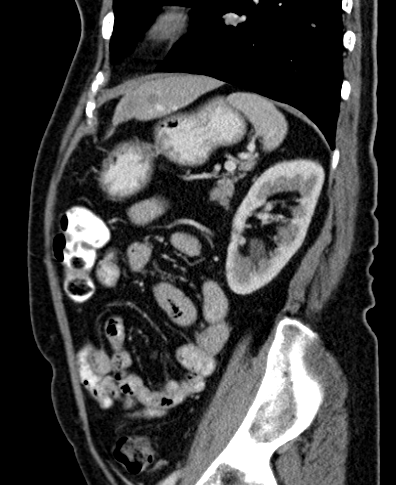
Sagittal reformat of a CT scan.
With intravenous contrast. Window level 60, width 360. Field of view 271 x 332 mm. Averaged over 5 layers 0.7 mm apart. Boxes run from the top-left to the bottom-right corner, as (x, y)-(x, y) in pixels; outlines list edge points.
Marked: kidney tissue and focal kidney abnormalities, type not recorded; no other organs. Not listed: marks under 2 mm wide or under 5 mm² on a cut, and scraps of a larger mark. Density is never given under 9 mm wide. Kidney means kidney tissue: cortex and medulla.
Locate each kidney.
Left kidney (224, 157)-(327, 297).
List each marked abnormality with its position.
No focal abnormality is marked in the left kidney on this image.